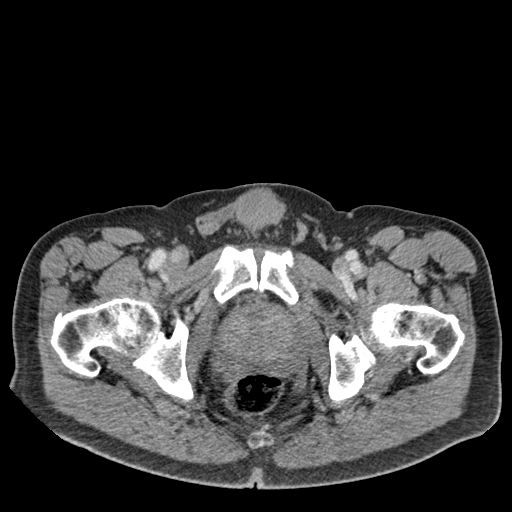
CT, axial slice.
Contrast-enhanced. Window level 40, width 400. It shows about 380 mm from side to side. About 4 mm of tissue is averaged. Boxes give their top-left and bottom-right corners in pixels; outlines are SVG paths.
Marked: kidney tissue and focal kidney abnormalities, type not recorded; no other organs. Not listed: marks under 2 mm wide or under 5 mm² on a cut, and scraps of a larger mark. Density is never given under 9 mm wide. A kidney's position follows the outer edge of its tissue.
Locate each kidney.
No kidney is on this slice, which lies about 18 cm below the level of the kidney.
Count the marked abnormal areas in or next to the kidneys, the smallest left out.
None.